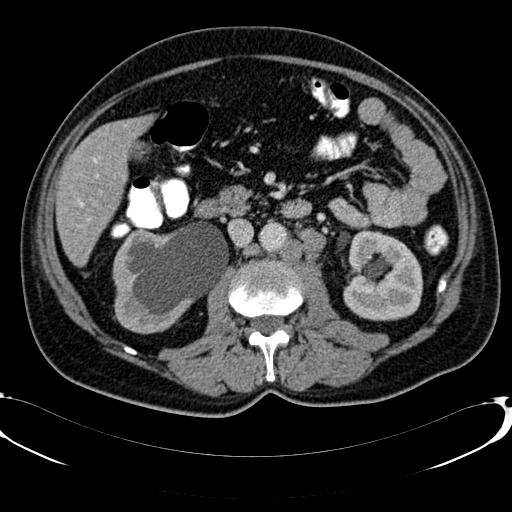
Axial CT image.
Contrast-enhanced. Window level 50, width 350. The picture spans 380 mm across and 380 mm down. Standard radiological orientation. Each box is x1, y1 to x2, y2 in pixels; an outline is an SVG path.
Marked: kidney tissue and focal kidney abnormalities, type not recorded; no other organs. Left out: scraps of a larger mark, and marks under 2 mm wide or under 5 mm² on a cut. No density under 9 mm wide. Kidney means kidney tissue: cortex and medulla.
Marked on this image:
Right kidney tissue: outline M138 229H145V231L157 237H160L163 241V245L158 250L151 249L146 246L140 247L136 249L132 254L133 260L129 264V267L135 274L138 275L136 282L131 289L133 297L141 306L151 313L159 315L167 313L183 301H187L189 303L185 312L174 324L161 332L148 334L135 333L134 331L127 329L117 320L115 314V299L117 298L118 291L117 286L113 280V261L116 258L117 253L120 250L123 242L132 232Z. Left kidney tissue: outline M361 232H377L384 234L385 236L396 238L401 243L406 245L418 260L420 268L422 269L423 292L422 298L420 299V305L418 310L410 317L394 319L393 321H373L372 319L358 317L346 306L344 300V291L353 278L360 275L365 276L369 282L378 284L392 270V266L390 264L385 263L384 258L378 253H376L373 256V259L368 264L365 265L360 272L354 271L352 265L349 262L350 248L352 247V241L354 236Z.
No focal abnormality is recorded in either kidney on this cut.